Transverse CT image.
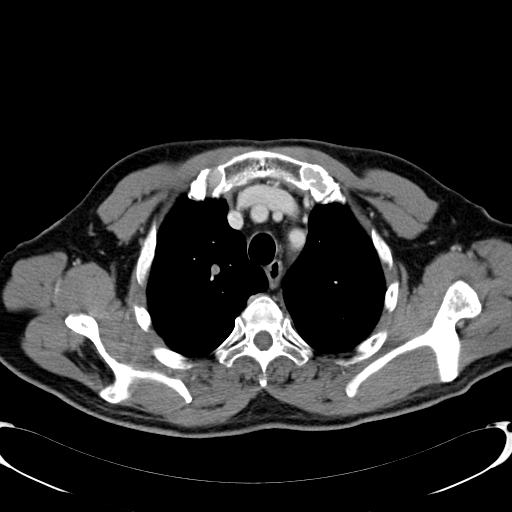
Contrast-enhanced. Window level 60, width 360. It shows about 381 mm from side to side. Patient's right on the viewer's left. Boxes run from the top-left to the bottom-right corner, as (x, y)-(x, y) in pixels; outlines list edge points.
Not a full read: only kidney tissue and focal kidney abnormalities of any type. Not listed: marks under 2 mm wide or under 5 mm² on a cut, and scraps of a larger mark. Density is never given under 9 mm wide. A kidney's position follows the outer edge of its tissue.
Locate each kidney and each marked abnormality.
The slice lies above the level of the kidneys, by roughly 24 cm; no kidney tissue is cut.